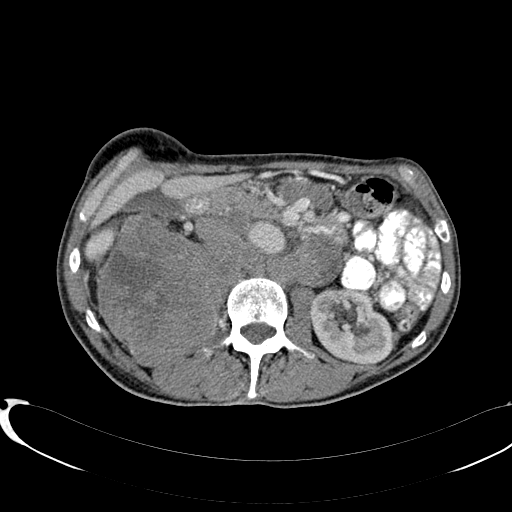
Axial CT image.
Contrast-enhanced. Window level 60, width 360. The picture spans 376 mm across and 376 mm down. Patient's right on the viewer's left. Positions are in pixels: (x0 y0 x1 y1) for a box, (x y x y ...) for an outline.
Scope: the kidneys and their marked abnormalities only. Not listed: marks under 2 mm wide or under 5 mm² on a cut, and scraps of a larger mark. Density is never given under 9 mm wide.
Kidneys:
Right kidney tissue: outline (107 228 114 228 112 231 114 234 114 237 116 240 114 241 114 244 112 248 110 249 110 251 106 254 105 257 101 259 86 260 84 256 84 245 89 240 91 234 99 229 106 229). Left kidney tissue: outline (337 290 357 291 358 293 366 294 370 298 371 304 374 309 389 322 392 331 392 336 394 339 394 347 392 352 383 361 378 362 376 364 358 364 348 362 337 358 321 345 316 335 312 321 312 303 316 296 323 292 335 292).
No focal lesion is recorded in either kidney on this cut.